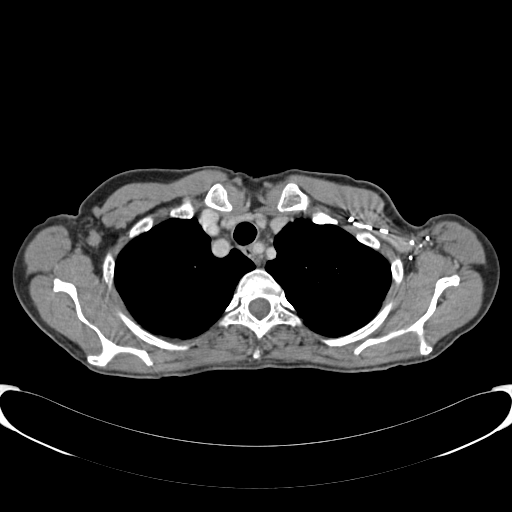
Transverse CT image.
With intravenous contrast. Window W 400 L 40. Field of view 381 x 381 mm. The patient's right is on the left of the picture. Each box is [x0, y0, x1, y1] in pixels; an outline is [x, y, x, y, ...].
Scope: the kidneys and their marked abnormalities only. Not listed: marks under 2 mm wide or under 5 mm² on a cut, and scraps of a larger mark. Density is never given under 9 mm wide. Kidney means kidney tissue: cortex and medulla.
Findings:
No kidney is on this slice, which lies roughly 21 cm above the level of the kidneys.